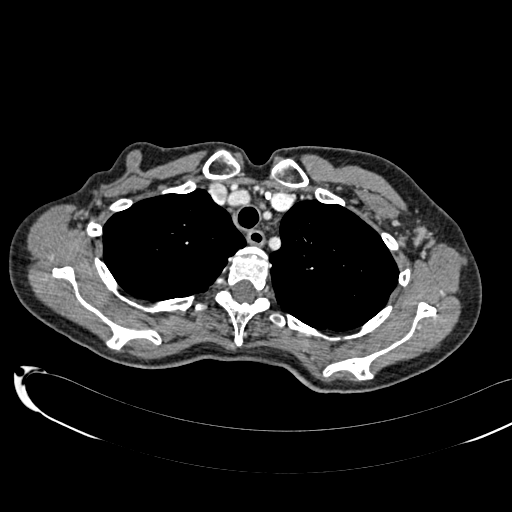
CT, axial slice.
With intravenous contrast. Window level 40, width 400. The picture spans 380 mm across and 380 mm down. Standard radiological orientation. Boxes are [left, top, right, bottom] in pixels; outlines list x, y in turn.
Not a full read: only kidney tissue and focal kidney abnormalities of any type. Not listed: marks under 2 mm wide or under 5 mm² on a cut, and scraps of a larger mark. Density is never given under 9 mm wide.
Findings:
This slice is roughly 20 cm above the level of the kidneys and shows no kidney.